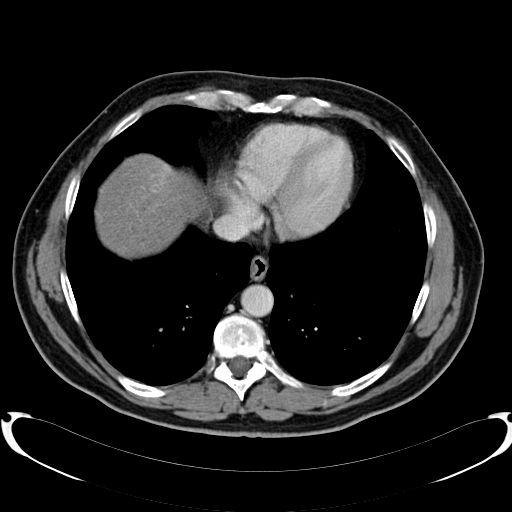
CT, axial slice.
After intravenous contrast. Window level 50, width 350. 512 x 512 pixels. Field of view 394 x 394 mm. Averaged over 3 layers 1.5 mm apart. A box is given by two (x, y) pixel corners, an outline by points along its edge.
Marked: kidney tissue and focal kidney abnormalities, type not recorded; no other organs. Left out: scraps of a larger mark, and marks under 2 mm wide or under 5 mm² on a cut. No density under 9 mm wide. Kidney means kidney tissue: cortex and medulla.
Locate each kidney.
This slice is about 7 cm above the level of the kidneys and shows no kidney.
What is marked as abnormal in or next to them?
None.